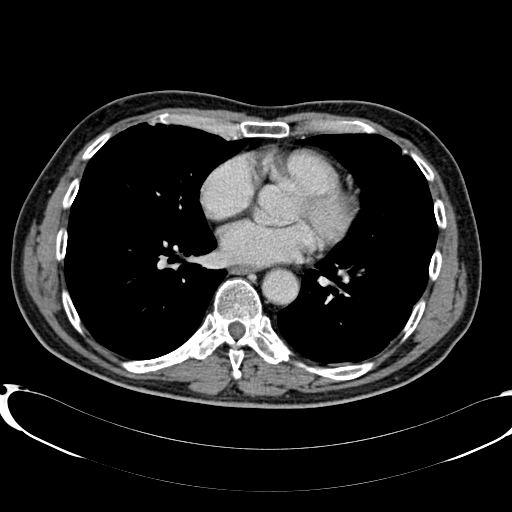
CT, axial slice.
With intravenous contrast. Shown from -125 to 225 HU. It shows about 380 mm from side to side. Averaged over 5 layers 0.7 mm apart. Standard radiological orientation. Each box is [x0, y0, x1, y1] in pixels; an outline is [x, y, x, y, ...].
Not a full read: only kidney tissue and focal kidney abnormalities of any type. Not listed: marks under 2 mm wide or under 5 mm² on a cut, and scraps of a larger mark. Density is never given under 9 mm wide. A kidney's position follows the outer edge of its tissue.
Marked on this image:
No kidney is on this slice, which lies roughly 15 cm above the level of the kidney.